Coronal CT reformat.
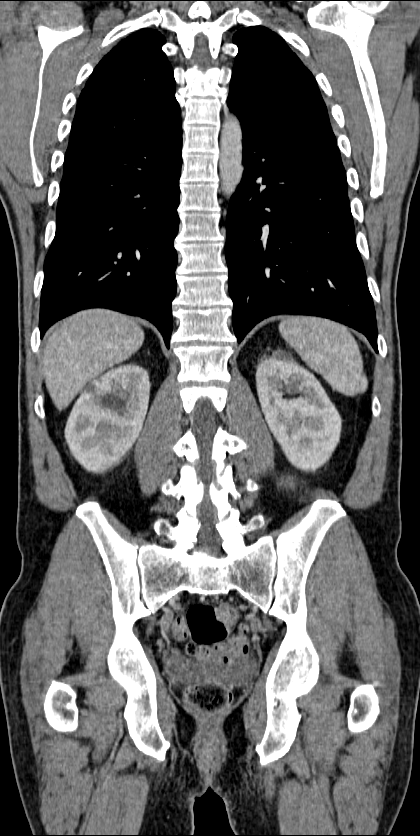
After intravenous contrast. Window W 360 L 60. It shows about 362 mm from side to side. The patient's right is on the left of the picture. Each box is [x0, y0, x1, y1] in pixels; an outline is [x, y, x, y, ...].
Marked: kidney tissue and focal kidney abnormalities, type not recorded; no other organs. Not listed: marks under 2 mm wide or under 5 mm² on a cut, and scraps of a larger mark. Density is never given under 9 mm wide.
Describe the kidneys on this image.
Right kidney tissue: outline [126, 364, 135, 364, 137, 366, 140, 366, 144, 368, 149, 375, 150, 395, 143, 425, 128, 453, 116, 465, 101, 472, 92, 472, 88, 470, 84, 465, 81, 465, 67, 444, 65, 437, 65, 428, 68, 417, 71, 413, 73, 406, 78, 400, 81, 392, 89, 394, 92, 394, 95, 392, 94, 389, 96, 387, 93, 381, 100, 381, 101, 376, 105, 374, 107, 371, 110, 371, 120, 366, 124, 366]. Left kidney tissue: outline [274, 350, 274, 356, 278, 360, 281, 360, 283, 362, 290, 362, 294, 360, 304, 367, 307, 371, 310, 371, 317, 378, 338, 411, 341, 418, 341, 432, 338, 444, 335, 447, 330, 458, 324, 465, 321, 465, 316, 470, 303, 470, 295, 465, 292, 465, 289, 459, 287, 458, 286, 454, 276, 441, 267, 423, 266, 417, 263, 414, 257, 388, 257, 369, 263, 357, 271, 355, 271, 352].
The right kidney has a focal lesion of 1.1 x 1.0 cm, lateral upper third, at [82, 382, 97, 395]; mean about 35 HU, darker than the nearby kidney tissue (about 100 HU).
Focal lesion of the right kidney, lateral upper third, at point (98, 380); drawn on only a few slices.
The left kidney has a focal lesion of 1.7 x 1.0 cm, upper third, at [273, 349, 295, 363]; attenuation near 30 HU, darker than the nearby kidney tissue (about 120 HU).